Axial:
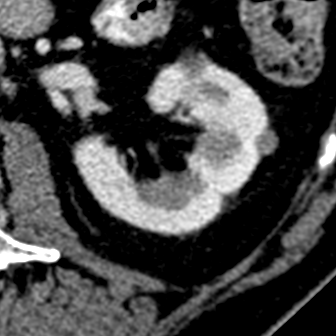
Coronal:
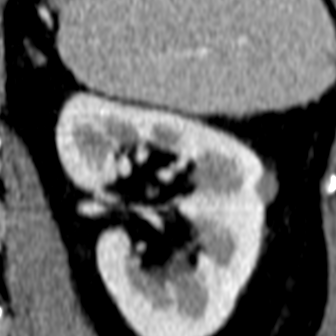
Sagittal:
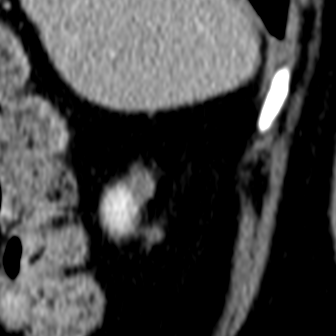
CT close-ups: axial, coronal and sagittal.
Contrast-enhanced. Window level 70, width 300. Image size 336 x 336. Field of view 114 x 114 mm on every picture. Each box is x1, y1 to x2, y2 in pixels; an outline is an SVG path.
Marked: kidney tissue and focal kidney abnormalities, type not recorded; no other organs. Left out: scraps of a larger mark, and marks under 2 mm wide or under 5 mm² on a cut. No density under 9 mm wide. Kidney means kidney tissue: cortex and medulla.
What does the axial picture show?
Left kidney tissue: outline M206 58L211 63L220 68H225L238 77L259 98L265 110L268 117V128L256 141L257 149L261 153L256 168L252 172L250 178L238 190H227L219 196V216L200 230L175 235L170 232L146 230L135 224L119 219L108 212L88 188L76 160V149L82 141L88 139H107L125 159L130 171L142 181H153L157 177L180 172L183 169L181 155L192 144L194 133L196 131V120L185 112H163L155 108L150 103V90L148 87L157 70H162L166 66L180 60L181 71L187 77L195 79L203 73Z.
10 mm focal lesion of the left kidney, anterior part, at x1=179 y1=48 x2=207 y2=81. 9 mm focal lesion of the left kidney, posterolateral part, at x1=217 y1=188 x2=243 y2=214. 9 mm focal lesion of the left kidney, lateral part, at x1=254 y1=128 x2=281 y2=158.
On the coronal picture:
Left kidney tissue: outline M82 92L92 93L95 96L102 97L108 101H120L125 105L134 106L140 110H169L184 118L194 119L206 127L216 128L226 136H234L239 140L244 141L257 156L263 174L257 183V191L261 200L266 204L258 257L256 263L252 267L245 289L239 294L236 307L231 312L228 319L211 335H139L122 315L110 293L105 288L99 268L97 251L100 239L110 233L119 232L124 234L132 245L139 249L141 262L146 270L152 273L162 274L179 265H191L196 261L197 238L193 227L183 213L186 195L194 182V171L189 163L180 162L171 150L155 145H132L125 151L124 156L119 161L120 175L109 188L105 190H89L75 184L68 175L63 165V161L59 157L54 129L58 124L66 103L77 93Z.
The left kidney has a focal lesion of 10 mm, lateral middle third, at x1=255 y1=170 x2=280 y2=204.
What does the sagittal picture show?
Left kidney tissue: outline M128 181L135 199L139 203L143 204V207L135 222L134 227L130 232L112 233L104 225V217L102 214L104 207V196L116 185L125 183Z.
Focal lesion of the left kidney, 10 mm, at x1=128 y1=169 x2=157 y2=204.
The focal lesion at x1=254 y1=128 x2=281 y2=158 (axial), x1=255 y1=170 x2=280 y2=204 (coronal) and x1=128 y1=169 x2=157 y2=204 (sagittal) is one and the same: left kidney, lateral middle third, 8 x 9 x 11 mm (transverse x AP x craniocaudal).